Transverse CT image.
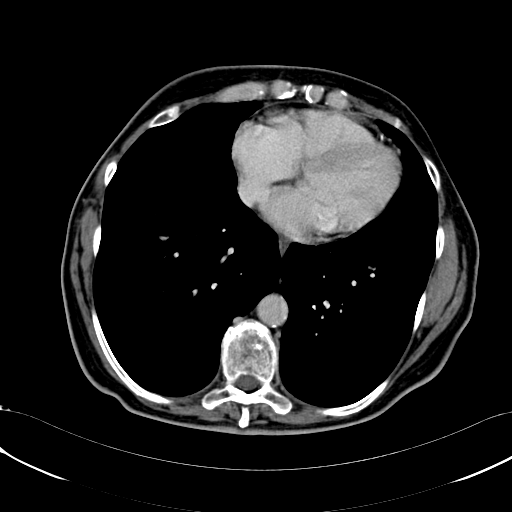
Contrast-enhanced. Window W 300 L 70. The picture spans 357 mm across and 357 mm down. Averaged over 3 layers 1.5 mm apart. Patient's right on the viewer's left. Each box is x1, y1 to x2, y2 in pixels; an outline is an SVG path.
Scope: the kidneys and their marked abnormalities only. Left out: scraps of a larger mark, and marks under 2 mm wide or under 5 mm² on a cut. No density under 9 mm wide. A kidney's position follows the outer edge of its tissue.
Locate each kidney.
No kidney is on this slice, which lies roughly 11 cm above the level of the kidneys.
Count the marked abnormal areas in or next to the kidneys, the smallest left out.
None.